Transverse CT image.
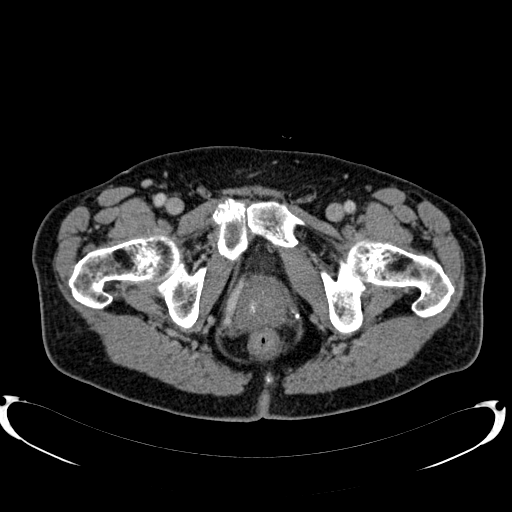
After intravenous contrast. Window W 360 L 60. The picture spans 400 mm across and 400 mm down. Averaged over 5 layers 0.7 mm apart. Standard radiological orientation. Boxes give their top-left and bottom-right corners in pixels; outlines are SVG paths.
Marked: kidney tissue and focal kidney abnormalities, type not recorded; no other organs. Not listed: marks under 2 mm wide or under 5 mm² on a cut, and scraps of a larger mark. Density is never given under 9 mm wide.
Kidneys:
This slice is roughly 19 cm below the level of the kidneys and shows no kidney.